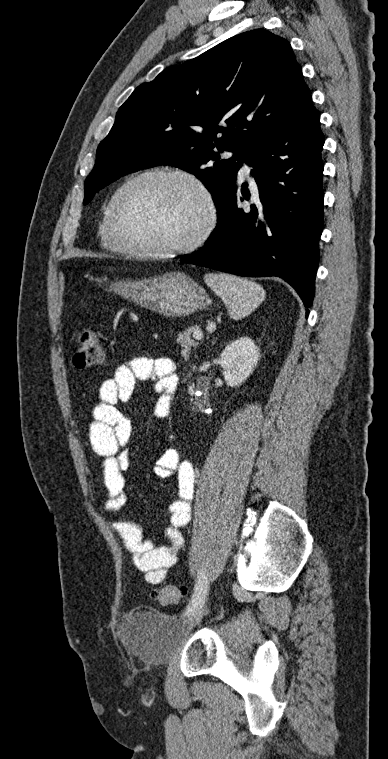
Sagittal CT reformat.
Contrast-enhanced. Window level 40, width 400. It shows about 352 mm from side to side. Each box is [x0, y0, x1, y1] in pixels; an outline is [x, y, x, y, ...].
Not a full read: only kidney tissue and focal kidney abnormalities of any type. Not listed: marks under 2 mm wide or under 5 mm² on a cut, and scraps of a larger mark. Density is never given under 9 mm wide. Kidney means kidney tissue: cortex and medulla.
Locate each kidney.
Left kidney [218, 336, 262, 388].
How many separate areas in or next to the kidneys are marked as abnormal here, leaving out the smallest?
None.
No focal abnormality is marked in the left kidney on this image.